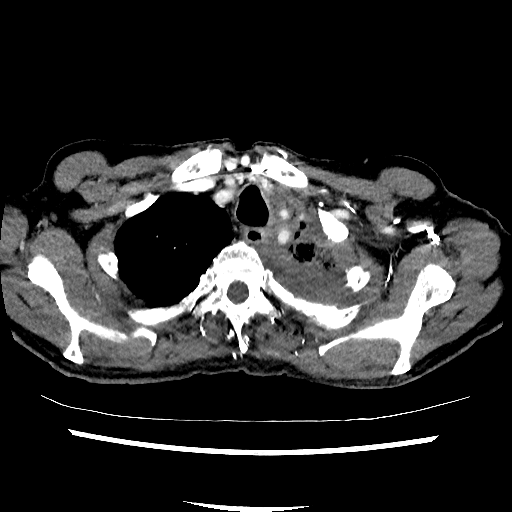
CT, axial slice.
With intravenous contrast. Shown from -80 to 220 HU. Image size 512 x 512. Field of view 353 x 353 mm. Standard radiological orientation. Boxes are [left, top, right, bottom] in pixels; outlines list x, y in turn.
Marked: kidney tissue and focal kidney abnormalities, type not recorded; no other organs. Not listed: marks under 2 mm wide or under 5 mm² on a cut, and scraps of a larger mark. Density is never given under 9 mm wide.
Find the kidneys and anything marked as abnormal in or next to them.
This slice is roughly 21 cm above the level of the kidneys and shows no kidney.